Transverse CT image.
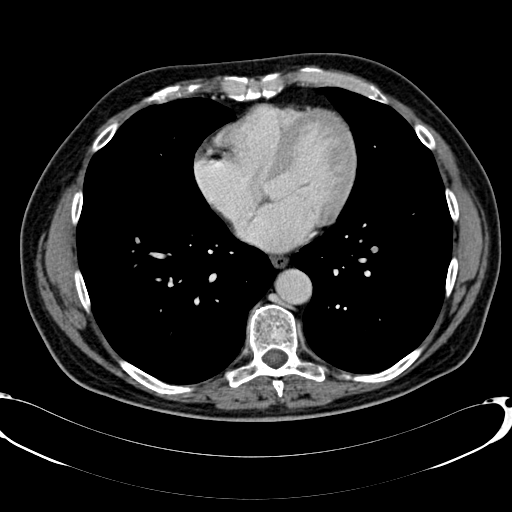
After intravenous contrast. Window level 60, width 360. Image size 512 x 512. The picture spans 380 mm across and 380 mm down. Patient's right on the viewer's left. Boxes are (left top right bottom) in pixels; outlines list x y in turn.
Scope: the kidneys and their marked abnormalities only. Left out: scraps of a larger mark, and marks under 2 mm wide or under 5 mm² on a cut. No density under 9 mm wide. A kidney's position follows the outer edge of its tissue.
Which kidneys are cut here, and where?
This slice is about 7 cm above the level of the kidneys and shows no kidney.
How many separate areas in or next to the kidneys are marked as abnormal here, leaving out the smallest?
None.